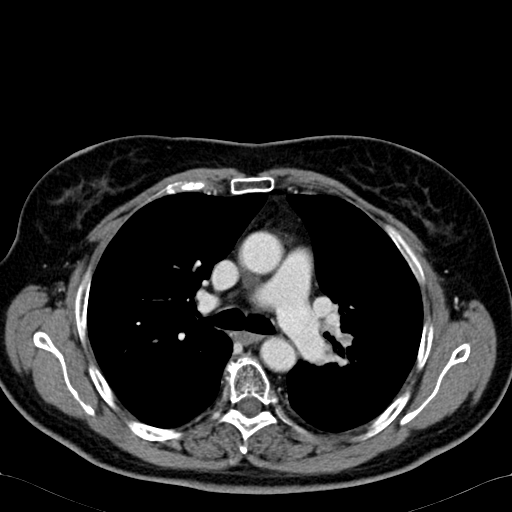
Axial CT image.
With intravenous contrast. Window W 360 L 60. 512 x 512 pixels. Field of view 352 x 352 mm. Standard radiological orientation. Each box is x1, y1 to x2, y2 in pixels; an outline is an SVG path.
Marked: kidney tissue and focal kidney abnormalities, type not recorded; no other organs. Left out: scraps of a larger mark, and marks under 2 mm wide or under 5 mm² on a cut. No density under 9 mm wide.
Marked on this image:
This slice is roughly 16 cm above the level of the kidney and shows no kidney.